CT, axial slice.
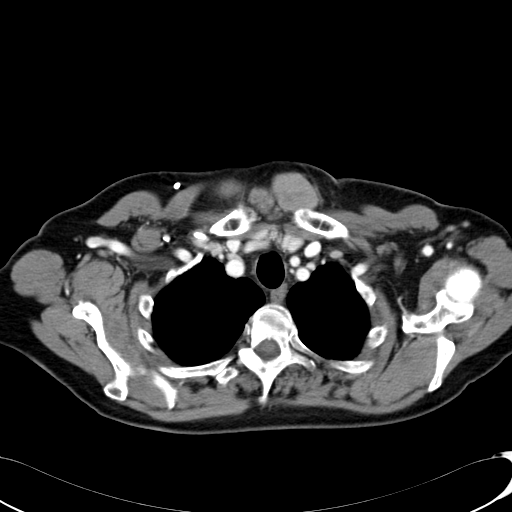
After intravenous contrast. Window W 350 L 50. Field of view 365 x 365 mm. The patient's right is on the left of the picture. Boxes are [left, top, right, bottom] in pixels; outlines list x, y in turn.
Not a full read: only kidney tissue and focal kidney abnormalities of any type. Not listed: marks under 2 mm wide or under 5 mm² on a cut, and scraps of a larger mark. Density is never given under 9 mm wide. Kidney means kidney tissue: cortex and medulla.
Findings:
The slice lies above the level of the kidneys, by about 21 cm; no kidney tissue is cut.